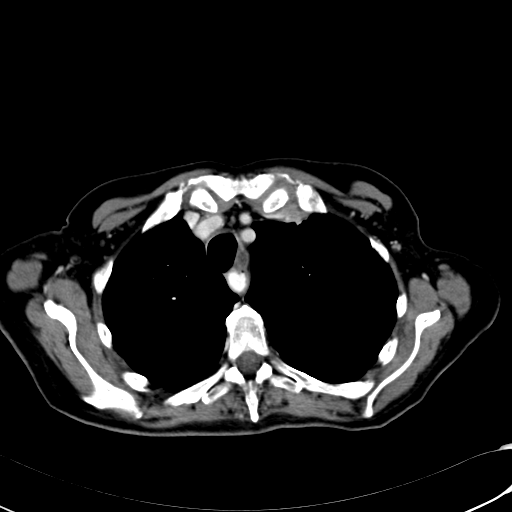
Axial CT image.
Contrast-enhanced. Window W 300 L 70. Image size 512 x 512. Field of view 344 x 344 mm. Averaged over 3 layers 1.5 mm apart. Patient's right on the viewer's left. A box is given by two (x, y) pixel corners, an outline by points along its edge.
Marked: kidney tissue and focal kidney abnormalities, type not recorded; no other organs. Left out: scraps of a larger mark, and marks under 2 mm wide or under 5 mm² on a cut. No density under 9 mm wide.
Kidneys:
The slice lies above the level of the kidneys, by roughly 19 cm; no kidney tissue is cut.